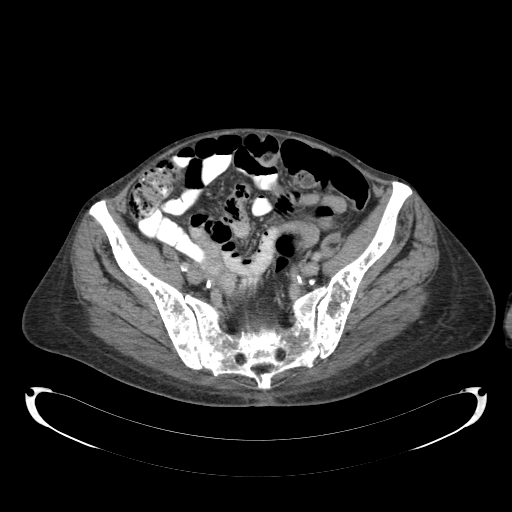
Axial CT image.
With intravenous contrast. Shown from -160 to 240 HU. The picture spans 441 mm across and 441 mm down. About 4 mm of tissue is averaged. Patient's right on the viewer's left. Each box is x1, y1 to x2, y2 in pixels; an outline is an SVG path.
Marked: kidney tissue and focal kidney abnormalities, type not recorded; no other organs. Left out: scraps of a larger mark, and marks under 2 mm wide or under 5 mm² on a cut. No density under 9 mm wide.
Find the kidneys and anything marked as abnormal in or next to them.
No kidney is on this slice, which lies about 4 cm below the level of the kidneys.